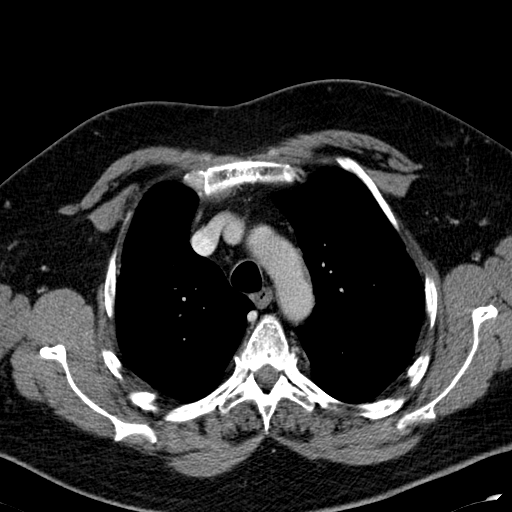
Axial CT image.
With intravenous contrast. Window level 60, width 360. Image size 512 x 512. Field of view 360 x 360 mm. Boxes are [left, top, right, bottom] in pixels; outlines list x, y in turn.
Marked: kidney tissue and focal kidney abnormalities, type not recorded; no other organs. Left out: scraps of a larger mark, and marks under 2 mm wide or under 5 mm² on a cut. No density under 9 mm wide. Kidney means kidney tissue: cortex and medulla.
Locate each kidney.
No kidney is on this slice, which lies about 21 cm above the level of the kidneys.
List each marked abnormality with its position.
None.